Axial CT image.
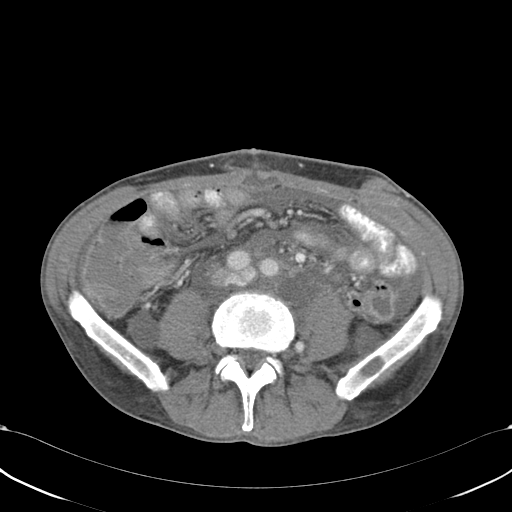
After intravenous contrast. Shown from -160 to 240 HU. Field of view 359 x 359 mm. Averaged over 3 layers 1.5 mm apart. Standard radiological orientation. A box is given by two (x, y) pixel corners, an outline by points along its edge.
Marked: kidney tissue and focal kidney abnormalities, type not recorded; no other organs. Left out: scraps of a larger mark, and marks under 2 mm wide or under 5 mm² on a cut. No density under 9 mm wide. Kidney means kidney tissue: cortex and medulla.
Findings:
This slice is less than 3 cm below the level of the kidney and shows no kidney.